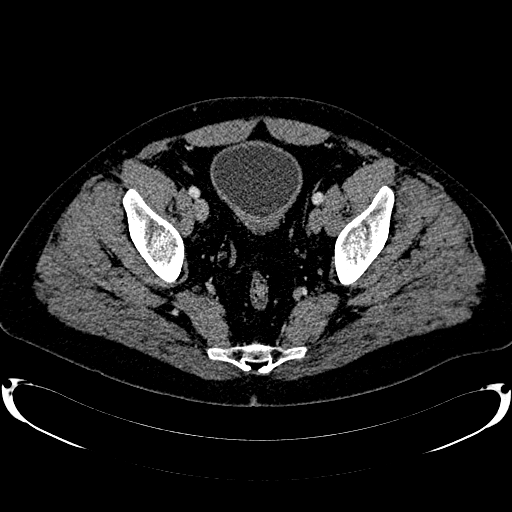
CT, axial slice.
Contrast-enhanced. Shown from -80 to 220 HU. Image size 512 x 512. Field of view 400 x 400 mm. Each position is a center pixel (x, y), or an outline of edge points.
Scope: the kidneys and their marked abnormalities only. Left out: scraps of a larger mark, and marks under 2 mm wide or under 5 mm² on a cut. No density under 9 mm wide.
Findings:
No kidney is on this slice, which lies about 15 cm below the level of the kidneys.